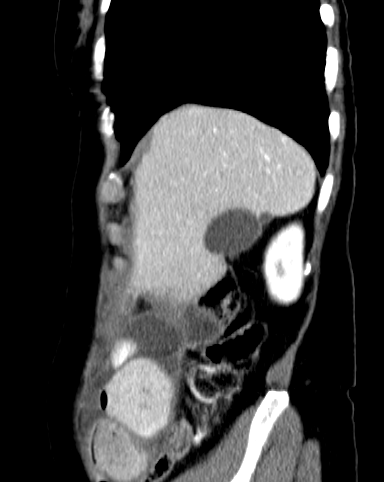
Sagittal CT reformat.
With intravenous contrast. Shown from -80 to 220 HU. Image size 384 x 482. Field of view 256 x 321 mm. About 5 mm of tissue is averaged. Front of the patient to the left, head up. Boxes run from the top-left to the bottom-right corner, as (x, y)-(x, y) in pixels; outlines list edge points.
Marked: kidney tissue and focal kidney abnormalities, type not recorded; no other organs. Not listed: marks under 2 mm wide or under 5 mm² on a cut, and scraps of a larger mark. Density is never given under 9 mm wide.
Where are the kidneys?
The right renal parenchyma is at (264, 223)-(306, 303).
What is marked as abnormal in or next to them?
The right kidney shows no marked focal abnormality here.